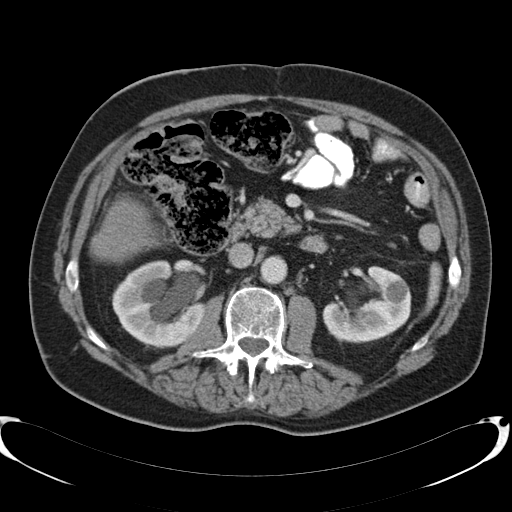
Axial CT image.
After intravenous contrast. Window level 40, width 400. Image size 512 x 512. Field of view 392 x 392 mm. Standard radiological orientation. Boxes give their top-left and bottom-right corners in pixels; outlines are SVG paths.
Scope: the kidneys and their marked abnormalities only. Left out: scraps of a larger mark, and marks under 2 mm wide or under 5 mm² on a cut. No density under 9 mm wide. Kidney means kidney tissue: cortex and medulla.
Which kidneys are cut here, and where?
Right kidney x1=112 y1=259 x2=206 y2=348; the slice crosses its mid portion. Left kidney tissue: outline M371 266H379L380 268L397 274L402 279L389 283L386 287L385 293L386 296L392 302L399 303L407 297L406 295L410 291L411 304L410 315L408 320L400 328L395 330L388 336L378 338L377 340L360 342L338 340L329 332L327 325L325 324L323 316L324 308L330 303H337L339 306L349 311L351 316H354L357 314L359 308L363 304L369 303L372 300H382L383 297L381 296L380 287L368 276V268H370Z; the slice crosses its mid portion.
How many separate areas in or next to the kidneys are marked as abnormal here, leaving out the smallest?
One.
- The left kidney has a focal abnormality of 1.8 x 1.8 cm, anterolateral part, at x1=384 y1=279 x2=409 y2=304; average density 30 HU, hypodense to the adjacent parenchyma (130 HU).